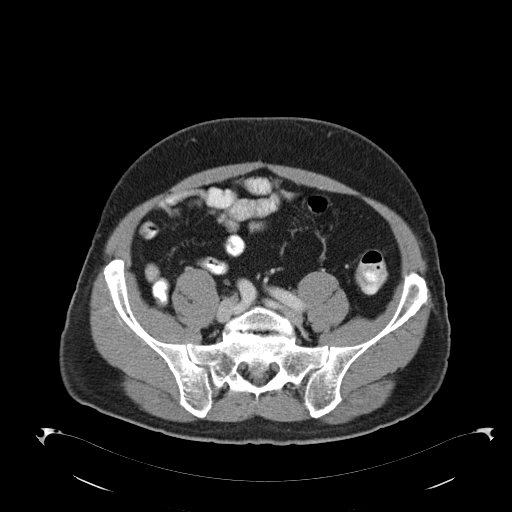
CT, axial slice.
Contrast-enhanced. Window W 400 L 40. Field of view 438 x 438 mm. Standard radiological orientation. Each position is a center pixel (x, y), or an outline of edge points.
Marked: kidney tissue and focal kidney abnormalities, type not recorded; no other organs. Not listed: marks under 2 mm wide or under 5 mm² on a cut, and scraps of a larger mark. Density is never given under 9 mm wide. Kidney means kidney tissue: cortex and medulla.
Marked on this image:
The slice lies below the level of the kidneys, by about 6 cm; no kidney tissue is cut.